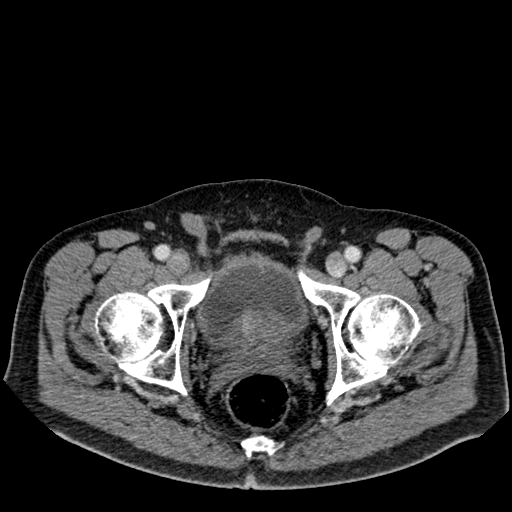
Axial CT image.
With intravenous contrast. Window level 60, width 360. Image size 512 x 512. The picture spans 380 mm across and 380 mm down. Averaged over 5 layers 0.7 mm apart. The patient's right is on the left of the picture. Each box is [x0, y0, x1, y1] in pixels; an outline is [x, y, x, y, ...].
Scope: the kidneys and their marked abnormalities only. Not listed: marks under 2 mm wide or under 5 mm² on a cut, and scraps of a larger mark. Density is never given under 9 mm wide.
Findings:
No kidney is on this slice, which lies roughly 16 cm below the level of the kidney.